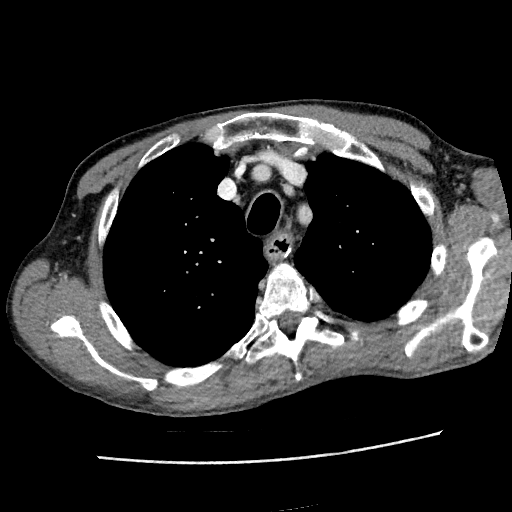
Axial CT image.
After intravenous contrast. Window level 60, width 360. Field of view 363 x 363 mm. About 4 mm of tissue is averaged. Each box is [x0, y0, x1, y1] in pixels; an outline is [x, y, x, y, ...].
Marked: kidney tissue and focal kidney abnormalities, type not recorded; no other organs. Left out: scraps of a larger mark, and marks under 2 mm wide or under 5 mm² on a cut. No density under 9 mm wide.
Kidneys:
No kidney is on this slice, which lies about 17 cm above the level of the kidneys.